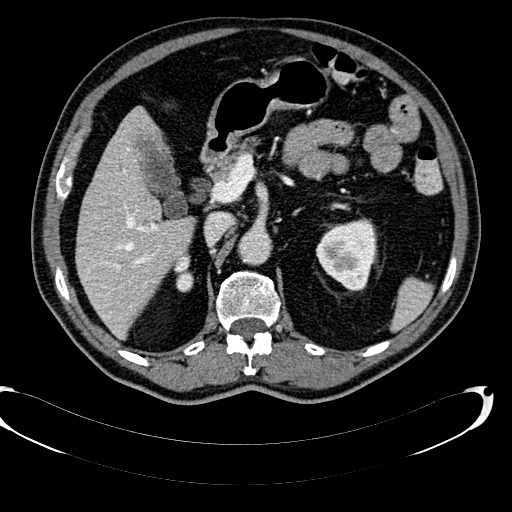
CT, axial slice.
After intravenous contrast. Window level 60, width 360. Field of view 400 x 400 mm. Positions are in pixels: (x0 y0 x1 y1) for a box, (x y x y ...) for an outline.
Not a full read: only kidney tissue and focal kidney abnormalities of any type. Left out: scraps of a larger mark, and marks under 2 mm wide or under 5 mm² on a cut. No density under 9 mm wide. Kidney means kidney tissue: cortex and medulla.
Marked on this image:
The right kidney is not seen on this cut. Left kidney tissue: outline (356 220 369 220 372 226 374 227 376 238 376 256 374 264 371 266 369 278 367 279 365 288 361 291 351 291 350 289 344 287 332 276 326 273 320 264 316 251 317 244 320 242 325 234 335 228 332 226 346 224), at the level of its upper third.
No focal abnormality is marked in the left kidney on this image.